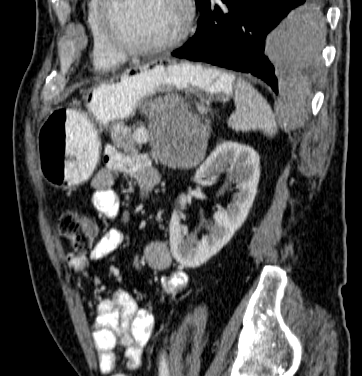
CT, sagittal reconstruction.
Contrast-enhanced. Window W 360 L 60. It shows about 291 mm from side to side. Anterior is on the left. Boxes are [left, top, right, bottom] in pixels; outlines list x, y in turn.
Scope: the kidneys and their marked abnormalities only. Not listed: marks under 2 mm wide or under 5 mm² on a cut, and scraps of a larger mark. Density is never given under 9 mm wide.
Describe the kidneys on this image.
Left kidney [167, 138, 262, 269].
No focal abnormality is marked in the left kidney on this image.